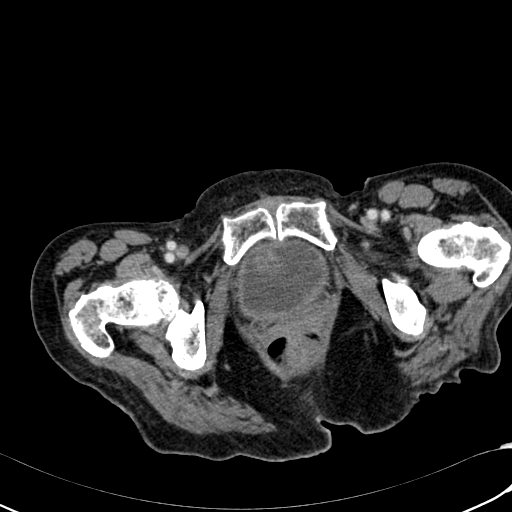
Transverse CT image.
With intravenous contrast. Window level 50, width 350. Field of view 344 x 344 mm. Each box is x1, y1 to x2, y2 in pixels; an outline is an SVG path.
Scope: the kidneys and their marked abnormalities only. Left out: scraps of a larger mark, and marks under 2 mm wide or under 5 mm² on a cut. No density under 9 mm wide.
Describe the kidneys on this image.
No kidney is on this slice, which lies roughly 18 cm below the level of the kidneys.